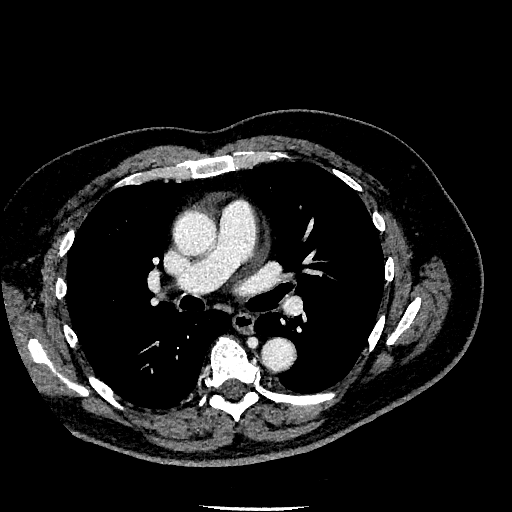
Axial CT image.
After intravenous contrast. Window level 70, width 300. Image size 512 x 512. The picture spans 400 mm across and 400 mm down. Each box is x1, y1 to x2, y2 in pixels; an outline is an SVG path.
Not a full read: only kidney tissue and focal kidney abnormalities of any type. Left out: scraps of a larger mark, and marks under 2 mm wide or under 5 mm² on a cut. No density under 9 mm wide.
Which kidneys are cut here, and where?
This slice is about 12 cm above the level of the kidney and shows no kidney.
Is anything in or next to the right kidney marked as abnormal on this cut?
No.
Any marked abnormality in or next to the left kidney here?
No.